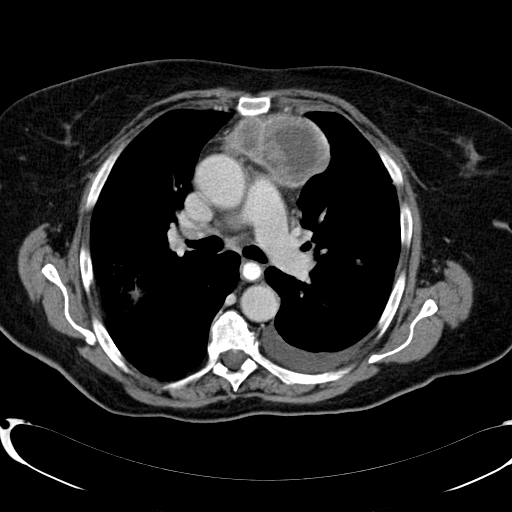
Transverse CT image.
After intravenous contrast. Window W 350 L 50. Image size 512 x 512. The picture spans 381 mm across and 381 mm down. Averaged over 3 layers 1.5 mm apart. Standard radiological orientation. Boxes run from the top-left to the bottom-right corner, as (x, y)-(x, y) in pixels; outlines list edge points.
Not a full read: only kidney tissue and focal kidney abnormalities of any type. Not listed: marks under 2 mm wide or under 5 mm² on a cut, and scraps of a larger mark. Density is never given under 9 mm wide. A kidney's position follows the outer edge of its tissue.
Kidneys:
No kidney is on this slice, which lies roughly 15 cm above the level of the kidneys.